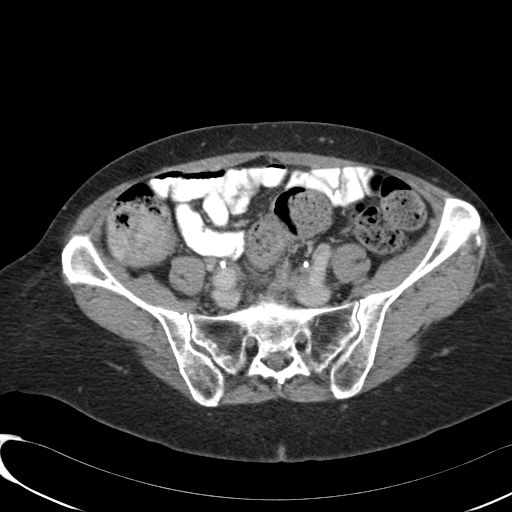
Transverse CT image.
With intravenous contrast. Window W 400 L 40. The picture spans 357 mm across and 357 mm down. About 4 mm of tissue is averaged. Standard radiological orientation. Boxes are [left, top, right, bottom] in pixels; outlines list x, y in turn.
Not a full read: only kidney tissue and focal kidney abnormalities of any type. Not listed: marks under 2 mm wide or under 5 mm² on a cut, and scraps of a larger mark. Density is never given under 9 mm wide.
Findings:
This slice is about 8 cm below the level of the kidneys and shows no kidney.